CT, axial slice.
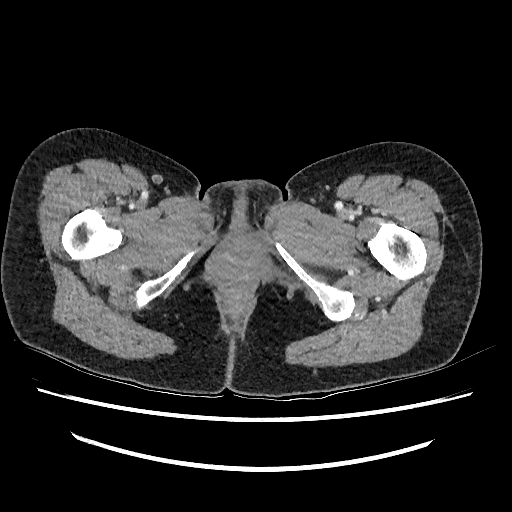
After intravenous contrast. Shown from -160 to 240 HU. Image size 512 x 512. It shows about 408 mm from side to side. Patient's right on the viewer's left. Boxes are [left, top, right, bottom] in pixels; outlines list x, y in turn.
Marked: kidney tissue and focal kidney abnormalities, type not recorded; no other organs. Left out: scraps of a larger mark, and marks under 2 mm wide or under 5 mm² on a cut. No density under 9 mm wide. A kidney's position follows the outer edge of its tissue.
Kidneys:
No kidney is on this slice, which lies roughly 25 cm below the level of the kidneys.